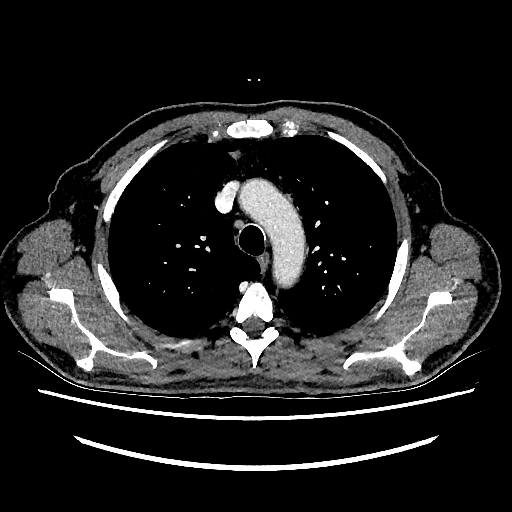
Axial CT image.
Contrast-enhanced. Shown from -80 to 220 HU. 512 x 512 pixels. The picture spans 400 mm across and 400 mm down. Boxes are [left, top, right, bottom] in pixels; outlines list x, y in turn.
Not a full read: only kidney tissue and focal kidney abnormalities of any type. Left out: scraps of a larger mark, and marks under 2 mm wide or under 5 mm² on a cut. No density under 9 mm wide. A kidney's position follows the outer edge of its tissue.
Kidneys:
The slice lies above the level of the kidneys, by about 18 cm; no kidney tissue is cut.